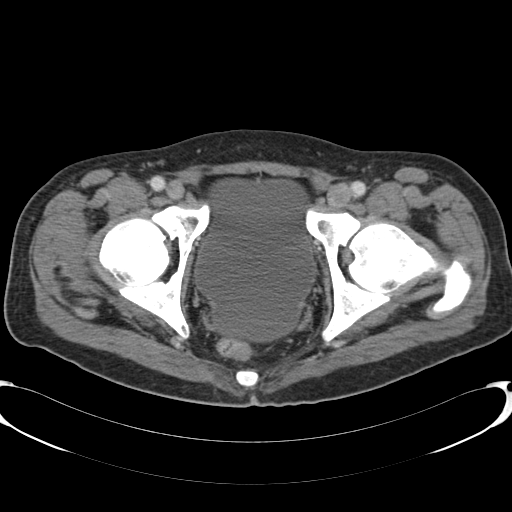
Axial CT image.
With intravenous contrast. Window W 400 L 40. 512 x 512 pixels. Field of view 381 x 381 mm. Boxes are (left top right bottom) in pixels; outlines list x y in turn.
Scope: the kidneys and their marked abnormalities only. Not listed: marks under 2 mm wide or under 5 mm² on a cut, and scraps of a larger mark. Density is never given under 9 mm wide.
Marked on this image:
No kidney is on this slice, which lies about 19 cm below the level of the kidneys.